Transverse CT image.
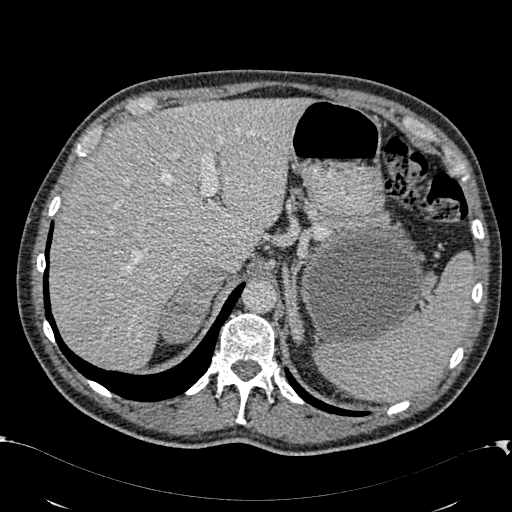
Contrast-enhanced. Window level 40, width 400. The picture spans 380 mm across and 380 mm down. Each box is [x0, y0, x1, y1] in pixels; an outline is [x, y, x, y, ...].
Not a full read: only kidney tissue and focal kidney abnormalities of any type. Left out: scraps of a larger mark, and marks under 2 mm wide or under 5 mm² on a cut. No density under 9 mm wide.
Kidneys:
The right kidney is not seen on this cut. On the left, this cut meets only the focal abnormality; it joins the kidney tissue on other slices.
| Finding and side | Description | Size on this cut | Attenuation | Position |
|---|---|---|---|---|
| focal abnormality, left kidney | - | 91 x 81 mm | average density 20 HU | outline [344, 226, 369, 226, 375, 228, 382, 228, 392, 234, 399, 236, 413, 251, 414, 256, 419, 264, 421, 273, 420, 289, 409, 311, 388, 328, 371, 335, 330, 337, 323, 334, 315, 324, 304, 297, 304, 277, 311, 259, 325, 239, 334, 230] |